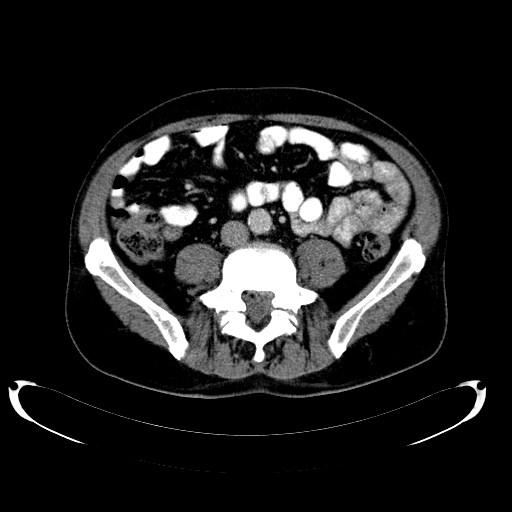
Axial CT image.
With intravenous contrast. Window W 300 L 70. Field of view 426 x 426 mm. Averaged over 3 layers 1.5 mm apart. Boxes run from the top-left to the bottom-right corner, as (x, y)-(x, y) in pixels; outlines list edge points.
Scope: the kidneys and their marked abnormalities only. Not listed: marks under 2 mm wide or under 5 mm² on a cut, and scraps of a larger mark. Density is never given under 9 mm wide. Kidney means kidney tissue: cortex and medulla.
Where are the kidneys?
No kidney is on this slice, which lies roughly 3 cm below the level of the kidneys.
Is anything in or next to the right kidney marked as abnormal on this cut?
No.
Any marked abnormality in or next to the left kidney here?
No.